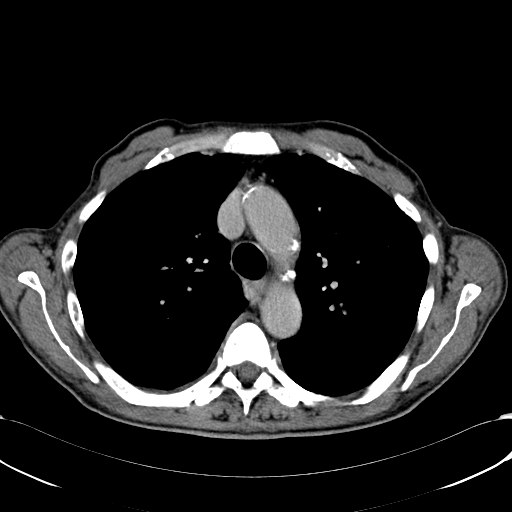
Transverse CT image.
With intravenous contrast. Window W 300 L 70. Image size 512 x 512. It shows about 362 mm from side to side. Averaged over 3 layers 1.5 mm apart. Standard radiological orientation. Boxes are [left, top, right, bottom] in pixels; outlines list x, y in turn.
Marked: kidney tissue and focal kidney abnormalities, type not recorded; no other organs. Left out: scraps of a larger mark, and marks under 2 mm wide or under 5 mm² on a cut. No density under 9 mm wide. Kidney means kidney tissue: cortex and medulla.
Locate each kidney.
This slice is roughly 20 cm above the level of the kidneys and shows no kidney.
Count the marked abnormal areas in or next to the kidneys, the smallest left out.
None.